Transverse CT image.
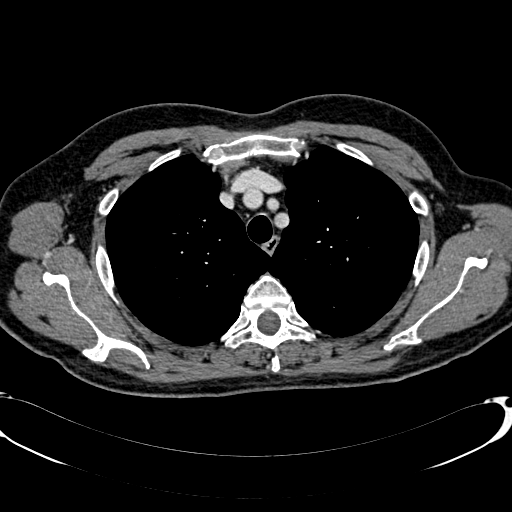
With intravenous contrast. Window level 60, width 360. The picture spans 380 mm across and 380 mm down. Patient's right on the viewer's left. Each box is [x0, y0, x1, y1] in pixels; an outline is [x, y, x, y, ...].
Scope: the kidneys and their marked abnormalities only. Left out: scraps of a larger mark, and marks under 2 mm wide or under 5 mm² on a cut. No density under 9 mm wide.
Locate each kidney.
No kidney is on this slice, which lies about 19 cm above the level of the kidneys.
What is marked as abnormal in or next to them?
None.